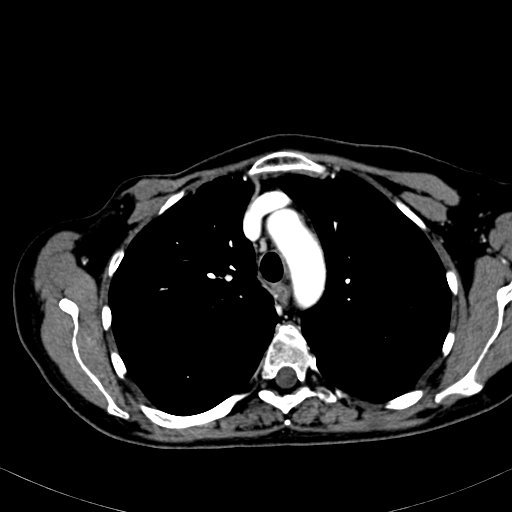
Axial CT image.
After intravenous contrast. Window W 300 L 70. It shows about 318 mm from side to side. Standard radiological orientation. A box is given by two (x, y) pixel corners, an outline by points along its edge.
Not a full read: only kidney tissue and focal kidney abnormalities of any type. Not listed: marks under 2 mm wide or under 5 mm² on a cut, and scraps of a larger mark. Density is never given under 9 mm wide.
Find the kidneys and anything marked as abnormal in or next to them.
This slice is roughly 18 cm above the level of the kidneys and shows no kidney.